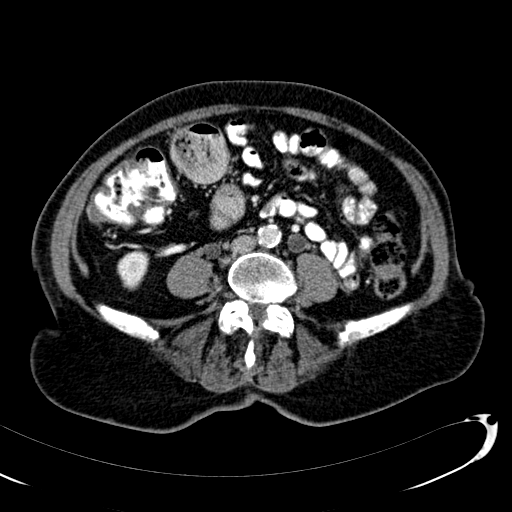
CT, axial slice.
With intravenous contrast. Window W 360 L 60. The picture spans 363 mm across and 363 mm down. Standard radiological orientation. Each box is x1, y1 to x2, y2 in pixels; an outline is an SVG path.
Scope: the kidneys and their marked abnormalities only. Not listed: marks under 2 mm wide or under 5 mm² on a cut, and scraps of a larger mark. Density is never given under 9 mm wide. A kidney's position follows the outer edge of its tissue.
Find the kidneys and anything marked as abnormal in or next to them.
Right kidney tissue: x1=116 y1=248 x2=152 y2=291; the slice crosses its lower pole. No left kidney on this image.
No abnormality is recorded in the right kidney on this cut.